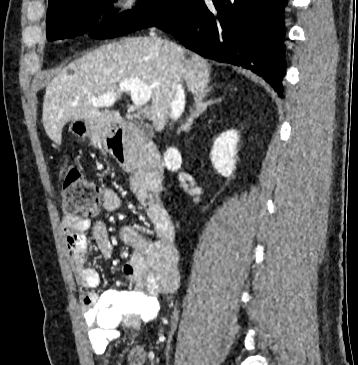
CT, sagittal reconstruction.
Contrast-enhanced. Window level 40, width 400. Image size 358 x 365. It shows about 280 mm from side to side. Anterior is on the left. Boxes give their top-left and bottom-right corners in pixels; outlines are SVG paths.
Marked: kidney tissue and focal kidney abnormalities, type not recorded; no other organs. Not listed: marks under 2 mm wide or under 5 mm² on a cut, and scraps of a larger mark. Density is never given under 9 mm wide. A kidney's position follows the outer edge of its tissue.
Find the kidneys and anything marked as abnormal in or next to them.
Right kidney tissue: outline M231 130L236 131L239 136V140L237 142L236 146L235 162L233 164V171L231 175L222 176L214 168L212 162V150L214 142L217 138L224 132Z.
No focal lesion is recorded in the right kidney on this cut.